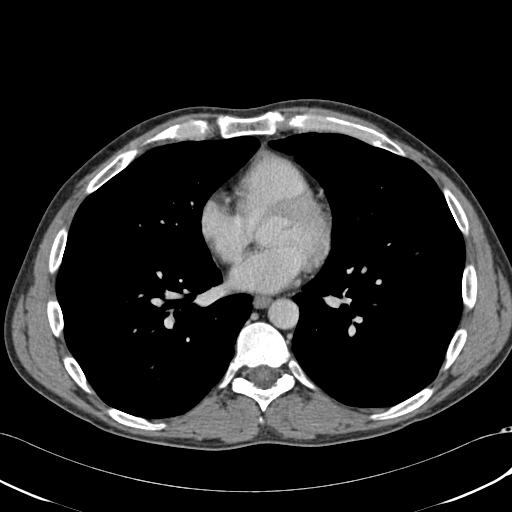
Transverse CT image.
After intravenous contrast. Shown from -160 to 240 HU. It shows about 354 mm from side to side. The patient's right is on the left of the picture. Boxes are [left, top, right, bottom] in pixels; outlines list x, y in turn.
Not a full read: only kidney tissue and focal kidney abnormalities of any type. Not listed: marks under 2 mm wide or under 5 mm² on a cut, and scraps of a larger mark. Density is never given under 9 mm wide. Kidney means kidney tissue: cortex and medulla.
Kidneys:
The slice lies above the level of the kidneys, by roughly 12 cm; no kidney tissue is cut.